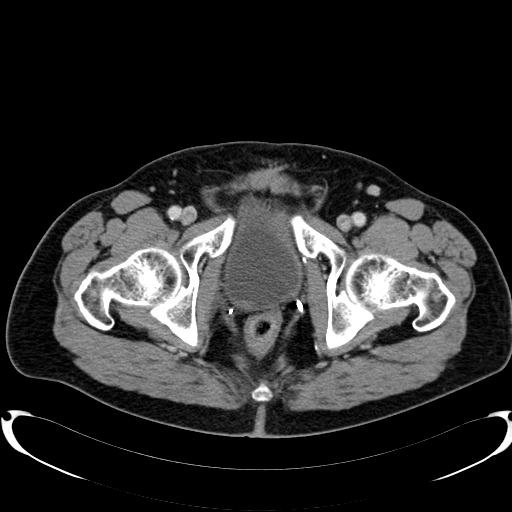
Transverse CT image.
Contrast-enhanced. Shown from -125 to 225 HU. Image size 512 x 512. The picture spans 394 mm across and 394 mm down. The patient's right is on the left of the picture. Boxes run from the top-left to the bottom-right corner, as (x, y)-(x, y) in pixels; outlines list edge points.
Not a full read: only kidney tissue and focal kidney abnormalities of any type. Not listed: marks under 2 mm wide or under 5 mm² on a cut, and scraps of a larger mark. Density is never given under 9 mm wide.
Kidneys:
This slice is about 18 cm below the level of the kidneys and shows no kidney.